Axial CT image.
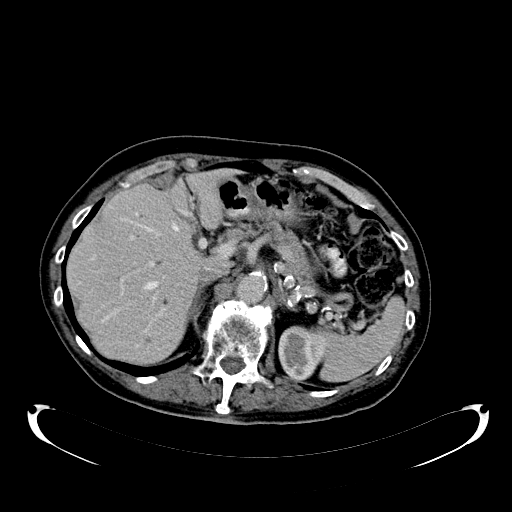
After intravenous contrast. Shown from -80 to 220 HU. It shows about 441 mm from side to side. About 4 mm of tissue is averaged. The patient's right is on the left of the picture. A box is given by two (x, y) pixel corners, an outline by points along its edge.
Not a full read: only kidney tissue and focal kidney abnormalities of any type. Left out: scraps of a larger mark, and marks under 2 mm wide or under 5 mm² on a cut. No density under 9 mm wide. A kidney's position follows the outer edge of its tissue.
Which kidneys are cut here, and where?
This cut lies at the very end of the right kidney. Left kidney tissue: (277, 324)-(326, 383); the slice crosses its upper pole.
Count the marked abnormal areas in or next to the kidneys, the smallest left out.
None to list on this cut.
No focal abnormality is marked in the left kidney on this image.